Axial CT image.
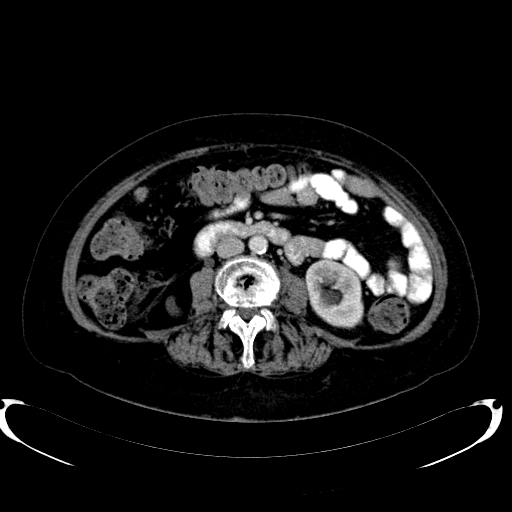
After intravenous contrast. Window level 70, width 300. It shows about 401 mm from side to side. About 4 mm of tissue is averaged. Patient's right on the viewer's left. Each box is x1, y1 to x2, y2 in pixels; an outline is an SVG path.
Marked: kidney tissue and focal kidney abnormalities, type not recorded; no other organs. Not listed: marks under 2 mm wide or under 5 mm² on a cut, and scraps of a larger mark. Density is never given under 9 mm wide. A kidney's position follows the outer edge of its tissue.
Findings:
The right kidney ends at about this level. Left kidney tissue: outline M319 260H333L334 262L342 264L343 266L349 268L360 281L361 302L363 303V317L361 318L360 322L356 324L354 327L333 326L332 324L328 323L326 320L320 317L313 309L312 304L310 303L308 286L306 285L305 276L308 268L313 263L318 262Z; the slice crosses its lower pole.
The left kidney shows no marked focal abnormality here.